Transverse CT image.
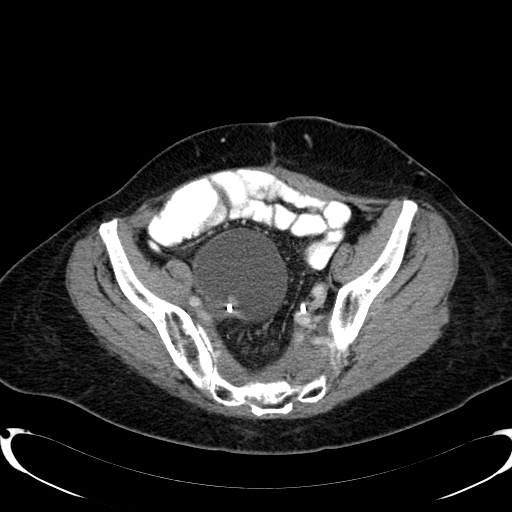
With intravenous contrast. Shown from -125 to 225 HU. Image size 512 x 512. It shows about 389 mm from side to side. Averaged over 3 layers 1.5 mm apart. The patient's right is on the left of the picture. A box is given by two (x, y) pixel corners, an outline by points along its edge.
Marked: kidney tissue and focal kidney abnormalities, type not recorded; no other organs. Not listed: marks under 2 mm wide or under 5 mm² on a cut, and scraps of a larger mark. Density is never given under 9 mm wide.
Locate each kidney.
No kidney is on this slice, which lies about 12 cm below the level of the kidneys.
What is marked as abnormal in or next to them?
None.